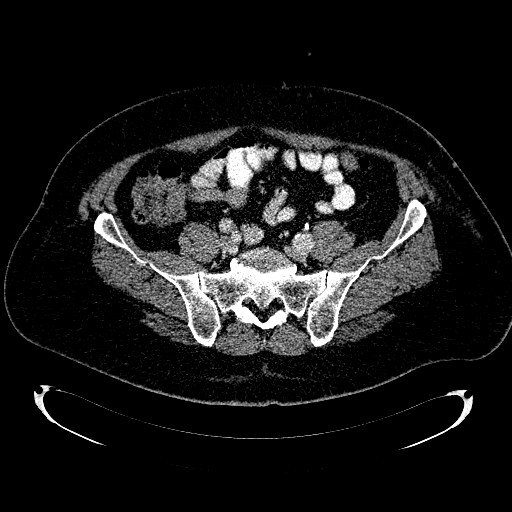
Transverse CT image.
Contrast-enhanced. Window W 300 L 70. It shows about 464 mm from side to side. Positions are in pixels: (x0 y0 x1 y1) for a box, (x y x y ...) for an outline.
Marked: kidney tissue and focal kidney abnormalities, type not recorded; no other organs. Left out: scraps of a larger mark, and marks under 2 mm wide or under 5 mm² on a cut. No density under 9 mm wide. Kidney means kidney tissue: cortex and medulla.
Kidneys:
The slice lies below the level of the kidneys, by about 9 cm; no kidney tissue is cut.